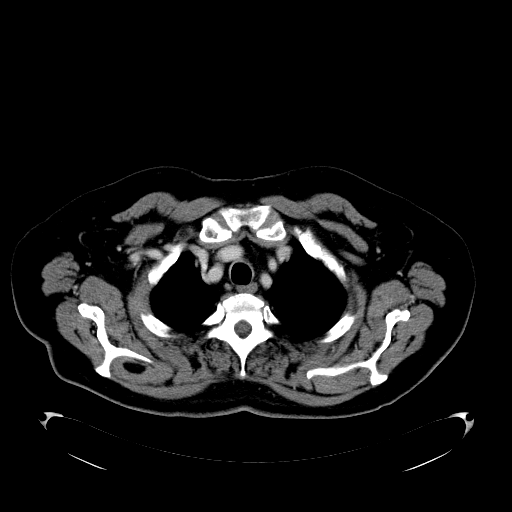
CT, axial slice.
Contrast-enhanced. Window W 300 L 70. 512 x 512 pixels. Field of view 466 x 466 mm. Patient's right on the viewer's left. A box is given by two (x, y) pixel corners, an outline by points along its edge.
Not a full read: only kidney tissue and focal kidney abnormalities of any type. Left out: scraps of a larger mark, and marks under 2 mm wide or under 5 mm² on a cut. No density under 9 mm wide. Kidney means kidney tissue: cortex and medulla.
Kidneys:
This slice is roughly 28 cm above the level of the kidneys and shows no kidney.